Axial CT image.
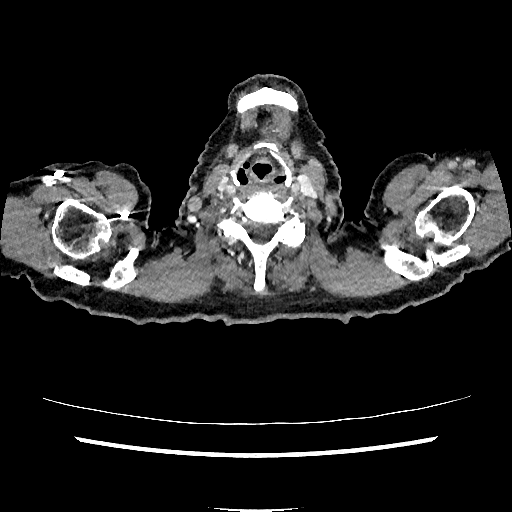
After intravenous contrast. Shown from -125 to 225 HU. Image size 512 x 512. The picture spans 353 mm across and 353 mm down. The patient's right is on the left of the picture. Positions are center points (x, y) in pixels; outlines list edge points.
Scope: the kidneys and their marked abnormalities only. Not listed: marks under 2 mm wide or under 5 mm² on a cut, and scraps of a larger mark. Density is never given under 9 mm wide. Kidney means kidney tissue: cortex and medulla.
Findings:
This slice is roughly 27 cm above the level of the kidneys and shows no kidney.